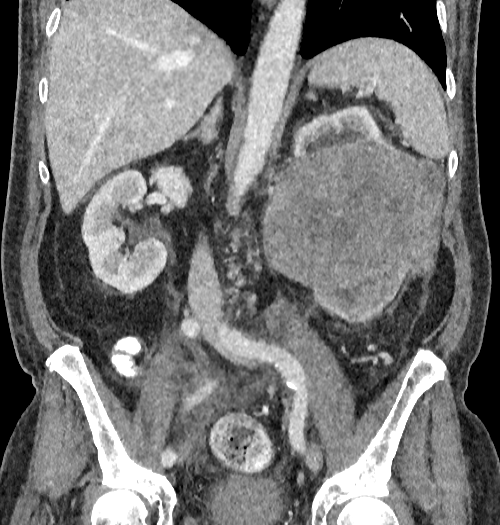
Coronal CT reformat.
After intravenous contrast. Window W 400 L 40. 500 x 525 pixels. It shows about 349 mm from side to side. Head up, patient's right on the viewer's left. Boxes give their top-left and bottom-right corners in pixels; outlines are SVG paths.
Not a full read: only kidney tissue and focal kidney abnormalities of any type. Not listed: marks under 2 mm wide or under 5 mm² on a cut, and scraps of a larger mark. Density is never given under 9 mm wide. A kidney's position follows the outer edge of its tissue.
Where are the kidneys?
Right kidney tissue: in two parts, outline M127 170H136L142 174L146 182V194L141 204L134 208L122 207L117 211L113 218V224L122 232L125 238V242L122 245L121 249L124 253H129L132 255L136 252L138 247L142 243H144L147 239L155 237L160 239L165 244L168 252L167 262L155 281L146 289L134 295H125L120 293L118 290L113 289L107 284L103 283L96 276L95 270L92 266V261L90 259L89 248L83 238V222L85 220L86 210L93 197L96 195L100 188L110 179Z and outline M170 168L178 171L187 180V197L184 203L182 204L176 203L163 190L159 185V183L153 178L156 173H159L162 170H166Z. Left kidney tissue: outline M343 108L368 109L379 125L381 132L388 142L357 143L346 146L328 147L326 149H321L309 155L300 156L296 158L294 150V139L298 129L307 122L320 115H328Z.
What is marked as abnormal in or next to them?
13.5 x 12.5 cm abnormality of the left kidney, outline M356 143H386L387 146L383 147V149L400 150L403 154H410L414 158H421L435 163L441 168L445 174L446 188L442 196V213L440 215L439 220L437 253L435 259L428 268H425L418 273H409L401 283V286L397 294L382 309L376 318L370 321L359 323H345L326 309L315 297V294L311 289L303 287L276 269L267 252L268 240L265 238V233L268 231L265 229L267 224L264 219L267 217L265 216V211L278 189L274 183L275 176L280 171H289L294 165L295 158L299 156L308 155L317 150L325 149L327 147H337Z; mean about 55 HU.
No abnormality is recorded in the right kidney on this cut.